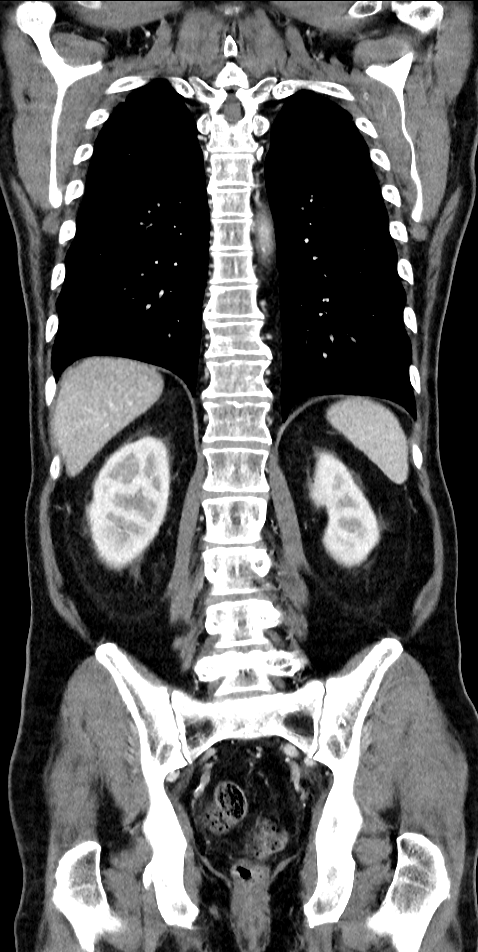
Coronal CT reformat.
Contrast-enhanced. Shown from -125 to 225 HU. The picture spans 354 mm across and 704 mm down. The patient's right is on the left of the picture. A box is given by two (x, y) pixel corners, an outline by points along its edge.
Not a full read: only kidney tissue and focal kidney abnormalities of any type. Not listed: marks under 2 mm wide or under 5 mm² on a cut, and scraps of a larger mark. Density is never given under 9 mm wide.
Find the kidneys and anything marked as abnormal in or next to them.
Right kidney (86, 436)-(172, 569). Left kidney tissue: (309, 451)-(382, 567).
No abnormality is recorded in either kidney on this cut.